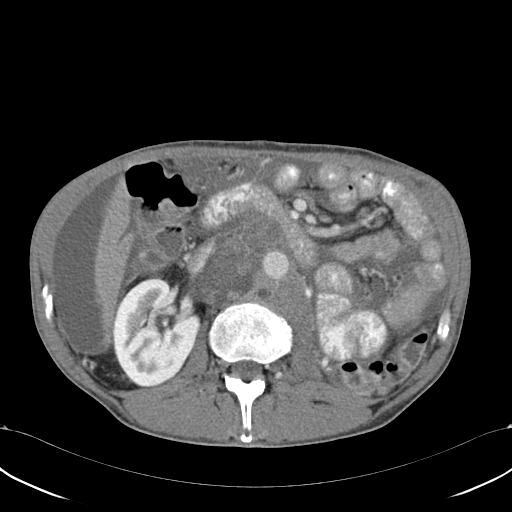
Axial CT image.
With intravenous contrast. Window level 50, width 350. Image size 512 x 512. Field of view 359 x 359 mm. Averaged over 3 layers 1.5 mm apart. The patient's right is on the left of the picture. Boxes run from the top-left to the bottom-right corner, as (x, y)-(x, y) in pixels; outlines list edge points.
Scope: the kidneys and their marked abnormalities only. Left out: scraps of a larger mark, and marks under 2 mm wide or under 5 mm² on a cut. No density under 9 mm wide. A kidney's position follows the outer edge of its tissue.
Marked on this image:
Right kidney tissue: outline (148, 279) (159, 279) (164, 281) (170, 287) (170, 297) (166, 307) (162, 314) (155, 319) (155, 327) (157, 328) (158, 333) (161, 337) (163, 336) (167, 329) (172, 328) (177, 323) (178, 319) (184, 319) (188, 317) (188, 314) (190, 313) (197, 315) (200, 318) (200, 328) (198, 329) (193, 349) (191, 350) (188, 357) (185, 359) (184, 364) (181, 366) (178, 372) (176, 372) (173, 377) (166, 379) (160, 384) (153, 386) (141, 386) (140, 384) (137, 384) (132, 379) (127, 377) (126, 372) (118, 362) (116, 354) (116, 343) (114, 342) (114, 322) (116, 321) (118, 308) (120, 307) (120, 304) (126, 297) (127, 293) (137, 285) (139, 285) (141, 282) (147, 281), at the level of its middle third. The left kidney is absent.
No lesion is recorded in the right kidney on this cut.